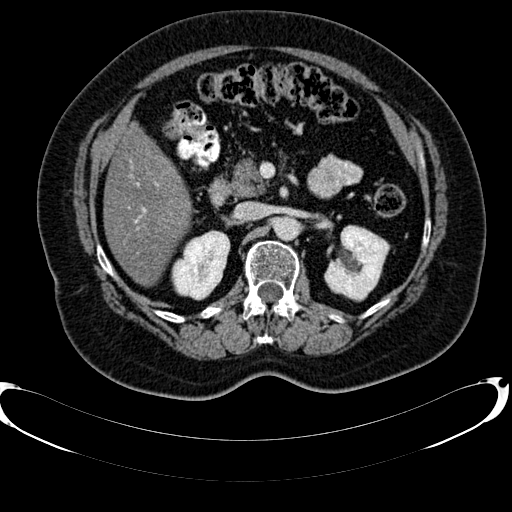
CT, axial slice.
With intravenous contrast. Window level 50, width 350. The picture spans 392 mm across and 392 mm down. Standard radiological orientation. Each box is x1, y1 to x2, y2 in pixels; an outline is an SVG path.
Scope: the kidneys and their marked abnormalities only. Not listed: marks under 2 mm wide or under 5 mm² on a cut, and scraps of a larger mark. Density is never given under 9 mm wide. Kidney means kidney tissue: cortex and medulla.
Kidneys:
Right kidney tissue: x1=171 y1=229 x2=232 y2=302. Left kidney x1=323 y1=223 x2=391 y2=302, cut through its interpolar region.
No focal abnormality is marked in either kidney on this image.